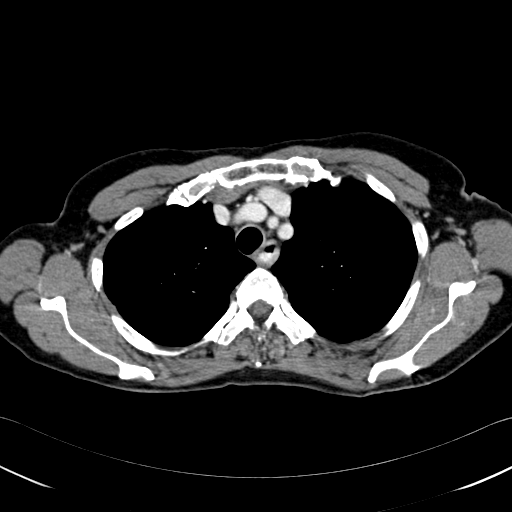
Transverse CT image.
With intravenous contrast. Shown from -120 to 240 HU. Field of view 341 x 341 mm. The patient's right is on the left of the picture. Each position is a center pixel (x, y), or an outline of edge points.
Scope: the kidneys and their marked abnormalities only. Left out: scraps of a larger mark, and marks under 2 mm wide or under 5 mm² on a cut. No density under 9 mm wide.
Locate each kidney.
No kidney is on this slice, which lies about 19 cm above the level of the kidneys.
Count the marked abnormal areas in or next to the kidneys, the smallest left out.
None.